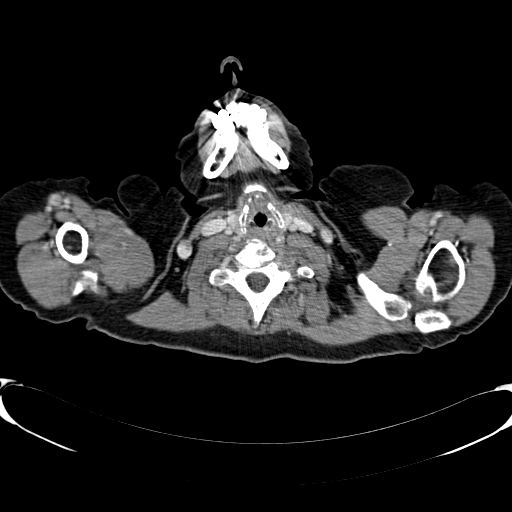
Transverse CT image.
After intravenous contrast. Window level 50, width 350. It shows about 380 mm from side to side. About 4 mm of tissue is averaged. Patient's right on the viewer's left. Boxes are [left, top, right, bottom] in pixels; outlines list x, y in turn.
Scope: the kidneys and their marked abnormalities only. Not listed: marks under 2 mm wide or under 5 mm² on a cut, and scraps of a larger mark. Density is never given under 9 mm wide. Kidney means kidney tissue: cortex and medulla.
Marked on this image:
No kidney is on this slice, which lies about 21 cm above the level of the kidneys.